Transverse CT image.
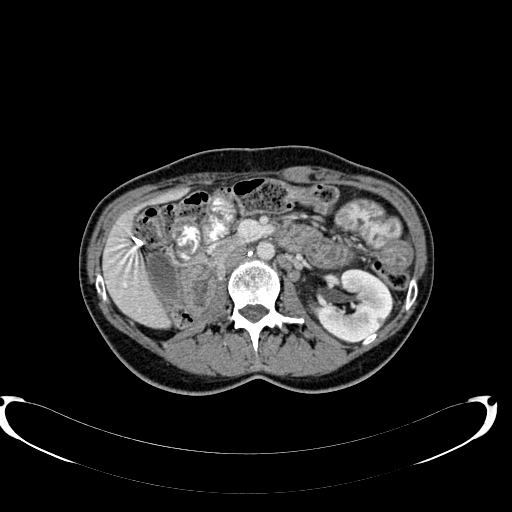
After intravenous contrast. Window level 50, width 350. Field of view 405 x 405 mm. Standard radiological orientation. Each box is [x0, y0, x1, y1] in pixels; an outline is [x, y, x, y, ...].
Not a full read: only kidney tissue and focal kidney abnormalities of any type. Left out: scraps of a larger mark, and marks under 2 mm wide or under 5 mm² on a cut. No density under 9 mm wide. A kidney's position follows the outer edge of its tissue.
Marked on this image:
The right renal fossa holds no kidney. The left renal parenchyma is at [314, 268, 395, 344]; the slice crosses its mid portion.
Abnormality of the left kidney, posterolateral part, 8 x 7 mm, at [375, 316, 387, 327].